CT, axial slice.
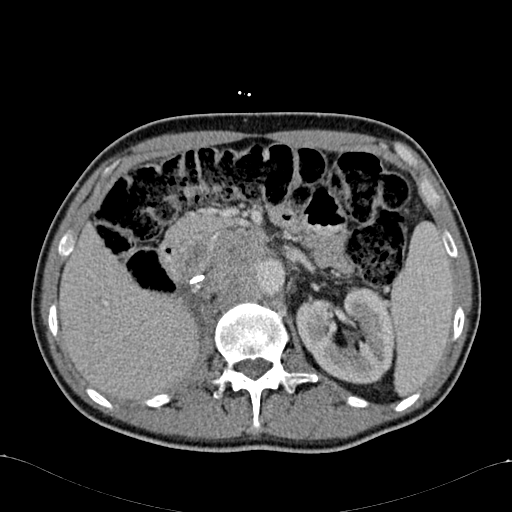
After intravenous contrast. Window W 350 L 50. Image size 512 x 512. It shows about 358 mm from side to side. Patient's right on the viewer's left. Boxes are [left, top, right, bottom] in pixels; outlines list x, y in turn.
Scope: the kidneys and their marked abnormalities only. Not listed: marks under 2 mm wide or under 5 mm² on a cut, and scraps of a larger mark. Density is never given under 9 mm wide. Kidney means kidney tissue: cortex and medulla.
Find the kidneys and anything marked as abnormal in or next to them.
There is no right kidney. The left renal parenchyma is at [293, 287, 396, 385].
No focal abnormality is marked in the left kidney on this image.